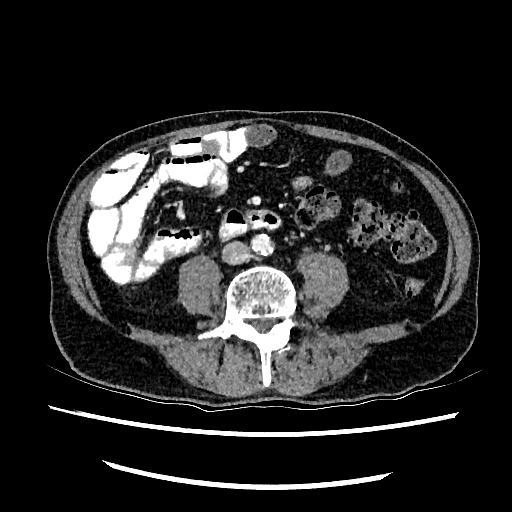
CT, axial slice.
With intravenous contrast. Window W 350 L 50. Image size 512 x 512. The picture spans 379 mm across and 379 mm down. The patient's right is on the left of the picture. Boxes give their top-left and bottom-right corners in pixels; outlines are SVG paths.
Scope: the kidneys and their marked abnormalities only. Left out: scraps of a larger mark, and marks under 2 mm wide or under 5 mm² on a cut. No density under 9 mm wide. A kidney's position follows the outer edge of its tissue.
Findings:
No kidney is on this slice, which lies about 3 cm below the level of the kidneys.